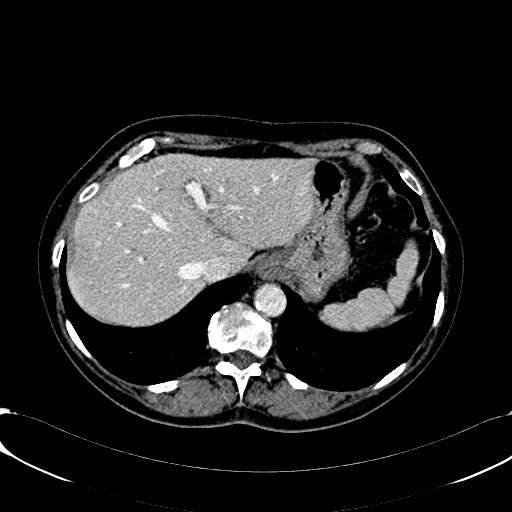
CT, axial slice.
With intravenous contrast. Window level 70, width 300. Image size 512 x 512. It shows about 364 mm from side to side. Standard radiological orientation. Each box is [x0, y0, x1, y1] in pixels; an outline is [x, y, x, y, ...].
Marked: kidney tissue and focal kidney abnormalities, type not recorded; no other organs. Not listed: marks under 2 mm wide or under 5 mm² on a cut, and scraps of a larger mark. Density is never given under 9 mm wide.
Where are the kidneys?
The slice lies above the level of the kidneys, by about 5 cm; no kidney tissue is cut.
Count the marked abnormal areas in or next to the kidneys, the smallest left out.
None.